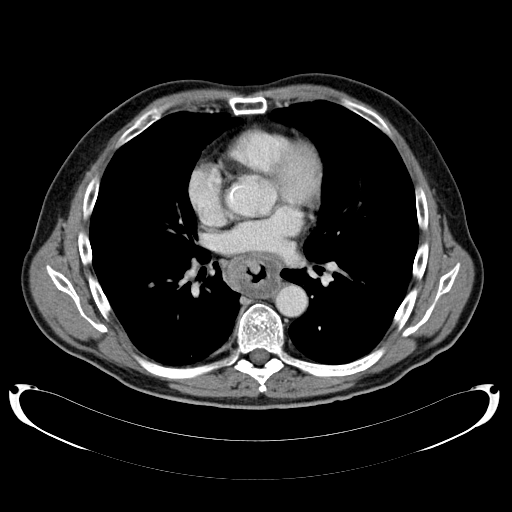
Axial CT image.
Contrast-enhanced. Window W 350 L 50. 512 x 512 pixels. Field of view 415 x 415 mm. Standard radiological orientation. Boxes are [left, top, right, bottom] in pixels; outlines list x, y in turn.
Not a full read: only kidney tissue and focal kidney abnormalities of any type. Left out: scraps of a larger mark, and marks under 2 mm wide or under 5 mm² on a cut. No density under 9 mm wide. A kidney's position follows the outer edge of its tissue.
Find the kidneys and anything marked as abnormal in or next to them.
No kidney is on this slice, which lies roughly 12 cm above the level of the kidneys.